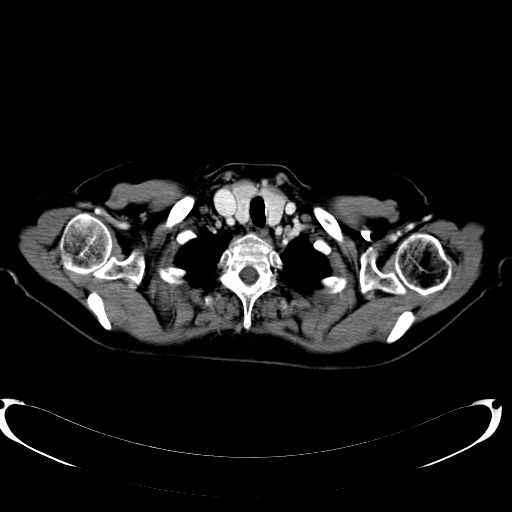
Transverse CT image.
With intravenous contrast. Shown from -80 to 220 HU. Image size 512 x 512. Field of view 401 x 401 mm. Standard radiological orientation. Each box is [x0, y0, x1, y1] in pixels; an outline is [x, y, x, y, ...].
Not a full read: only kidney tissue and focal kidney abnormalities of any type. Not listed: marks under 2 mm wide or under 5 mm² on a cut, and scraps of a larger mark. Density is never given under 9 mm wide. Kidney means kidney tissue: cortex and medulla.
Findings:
No kidney is on this slice, which lies roughly 22 cm above the level of the kidneys.